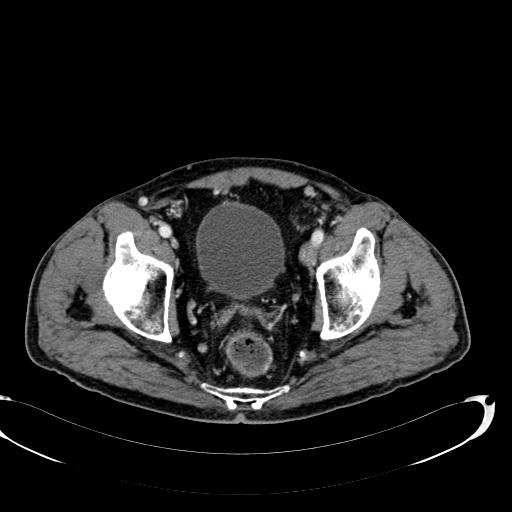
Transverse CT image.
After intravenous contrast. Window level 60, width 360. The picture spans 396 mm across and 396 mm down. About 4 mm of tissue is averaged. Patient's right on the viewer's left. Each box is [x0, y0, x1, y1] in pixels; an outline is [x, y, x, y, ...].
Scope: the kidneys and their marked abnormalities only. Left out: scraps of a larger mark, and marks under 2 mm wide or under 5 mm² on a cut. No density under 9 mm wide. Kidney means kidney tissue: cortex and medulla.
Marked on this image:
The slice lies below the level of the kidney, by roughly 14 cm; no kidney tissue is cut.